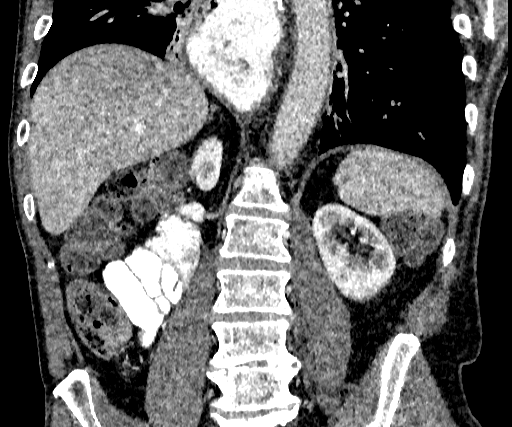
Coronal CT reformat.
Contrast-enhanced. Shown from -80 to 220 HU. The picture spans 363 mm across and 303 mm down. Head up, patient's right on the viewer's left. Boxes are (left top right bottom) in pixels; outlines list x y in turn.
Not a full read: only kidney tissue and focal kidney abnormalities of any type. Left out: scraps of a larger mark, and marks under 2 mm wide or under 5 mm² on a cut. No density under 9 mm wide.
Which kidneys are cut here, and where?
Right kidney tissue: outline (211 138 216 138 219 140 221 144 222 161 220 166 219 178 217 180 216 185 210 190 203 190 198 186 196 182 195 175 192 171 192 162 193 157 196 154 196 150 199 146 206 139). Left kidney tissue: outline (330 202 336 202 338 204 346 206 372 222 385 236 395 256 395 273 389 281 389 283 375 296 368 298 367 300 354 300 353 298 344 294 339 289 339 287 328 272 320 254 315 237 315 232 313 230 313 222 315 220 317 210 321 206 328 204).
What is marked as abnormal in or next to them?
No abnormality is recorded in either kidney on this cut.